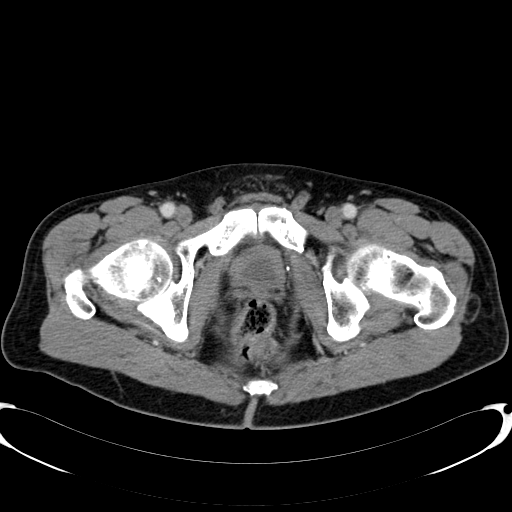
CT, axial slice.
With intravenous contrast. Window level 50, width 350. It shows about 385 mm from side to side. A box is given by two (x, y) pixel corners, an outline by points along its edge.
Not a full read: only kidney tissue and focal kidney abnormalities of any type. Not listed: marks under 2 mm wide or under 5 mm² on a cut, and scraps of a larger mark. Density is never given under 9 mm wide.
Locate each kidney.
This slice is roughly 17 cm below the level of the kidneys and shows no kidney.
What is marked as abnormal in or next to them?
None.